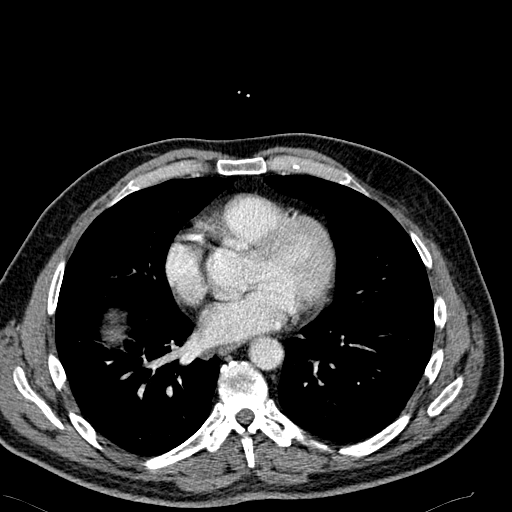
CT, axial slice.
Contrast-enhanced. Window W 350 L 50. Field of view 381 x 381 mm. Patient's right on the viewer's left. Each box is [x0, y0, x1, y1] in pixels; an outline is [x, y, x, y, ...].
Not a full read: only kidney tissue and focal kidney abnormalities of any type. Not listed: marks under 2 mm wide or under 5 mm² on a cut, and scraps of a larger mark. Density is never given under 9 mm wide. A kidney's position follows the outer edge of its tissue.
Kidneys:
This slice is about 11 cm above the level of the kidneys and shows no kidney.